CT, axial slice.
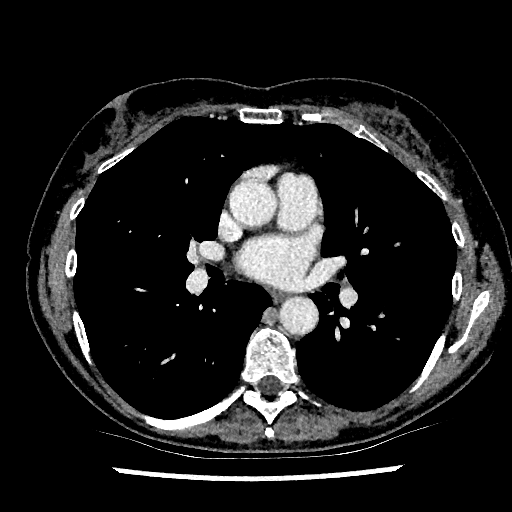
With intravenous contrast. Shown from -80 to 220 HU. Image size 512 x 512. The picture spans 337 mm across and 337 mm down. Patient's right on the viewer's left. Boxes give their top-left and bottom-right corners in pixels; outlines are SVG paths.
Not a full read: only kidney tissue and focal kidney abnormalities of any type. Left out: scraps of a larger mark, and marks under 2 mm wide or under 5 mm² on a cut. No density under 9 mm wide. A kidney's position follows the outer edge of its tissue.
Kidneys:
The slice lies above the level of the kidneys, by roughly 13 cm; no kidney tissue is cut.